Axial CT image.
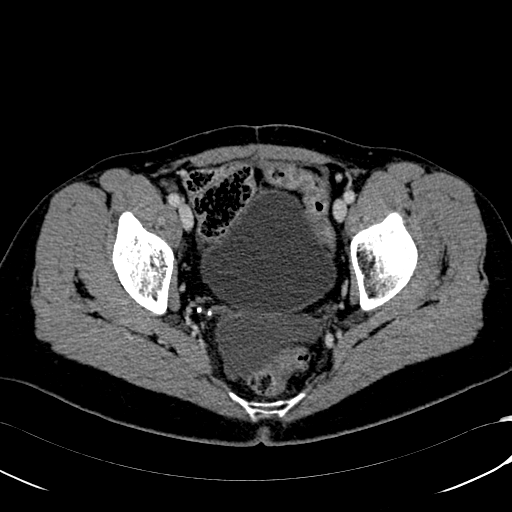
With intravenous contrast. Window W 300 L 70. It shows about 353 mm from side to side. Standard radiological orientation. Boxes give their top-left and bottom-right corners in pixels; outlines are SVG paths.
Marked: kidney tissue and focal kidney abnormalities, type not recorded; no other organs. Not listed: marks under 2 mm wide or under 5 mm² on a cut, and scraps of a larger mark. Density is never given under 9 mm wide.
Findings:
No kidney is on this slice, which lies roughly 14 cm below the level of the kidneys.